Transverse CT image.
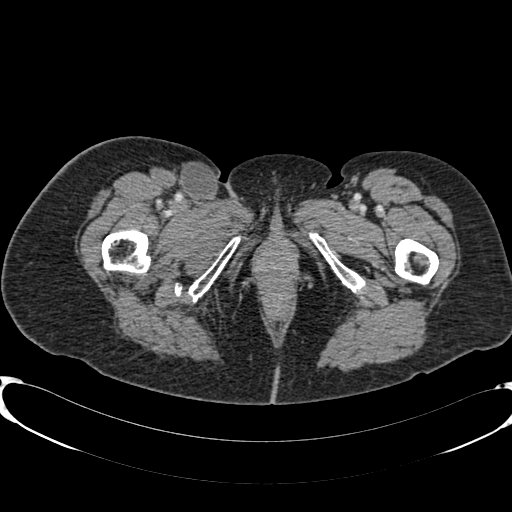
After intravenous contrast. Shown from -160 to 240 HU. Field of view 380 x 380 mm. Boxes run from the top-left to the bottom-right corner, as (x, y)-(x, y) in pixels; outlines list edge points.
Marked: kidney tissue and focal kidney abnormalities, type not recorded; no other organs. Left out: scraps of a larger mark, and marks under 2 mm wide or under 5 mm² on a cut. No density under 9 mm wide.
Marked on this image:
This slice is about 21 cm below the level of the kidneys and shows no kidney.